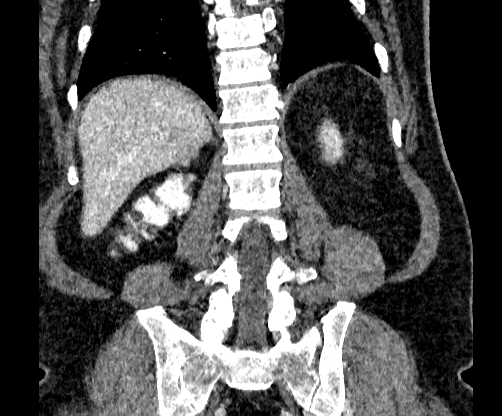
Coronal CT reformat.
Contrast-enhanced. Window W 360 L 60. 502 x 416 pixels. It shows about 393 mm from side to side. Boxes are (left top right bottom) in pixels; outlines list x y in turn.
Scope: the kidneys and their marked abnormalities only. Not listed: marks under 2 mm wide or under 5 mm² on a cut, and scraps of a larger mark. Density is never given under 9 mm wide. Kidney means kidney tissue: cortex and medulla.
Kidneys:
The right kidney is not seen on this cut. The left renal parenchyma is at (320 122 342 162).
No focal abnormality is marked in the left kidney on this image.